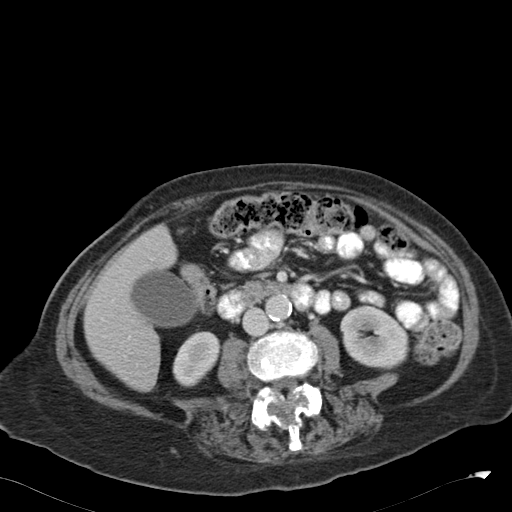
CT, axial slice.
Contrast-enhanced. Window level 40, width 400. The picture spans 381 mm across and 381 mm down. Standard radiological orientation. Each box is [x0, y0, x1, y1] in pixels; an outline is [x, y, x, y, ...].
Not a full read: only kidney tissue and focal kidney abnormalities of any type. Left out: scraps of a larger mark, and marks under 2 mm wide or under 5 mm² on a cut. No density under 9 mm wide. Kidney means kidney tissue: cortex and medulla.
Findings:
Right kidney tissue: [171, 330, 221, 389], cut through its lower pole. The left renal parenchyma is at [339, 304, 410, 370], cut through its lower pole.
No lesion is recorded in either kidney on this cut.